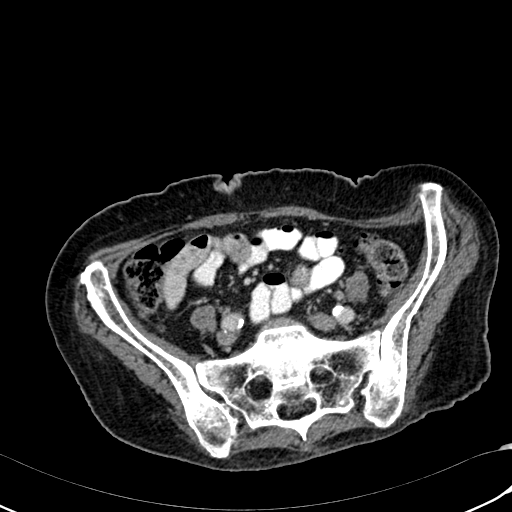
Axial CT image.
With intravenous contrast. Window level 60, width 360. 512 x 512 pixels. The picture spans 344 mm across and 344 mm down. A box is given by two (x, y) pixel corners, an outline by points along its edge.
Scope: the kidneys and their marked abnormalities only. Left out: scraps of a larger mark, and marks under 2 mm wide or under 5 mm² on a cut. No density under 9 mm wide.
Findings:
The slice lies below the level of the kidneys, by about 6 cm; no kidney tissue is cut.